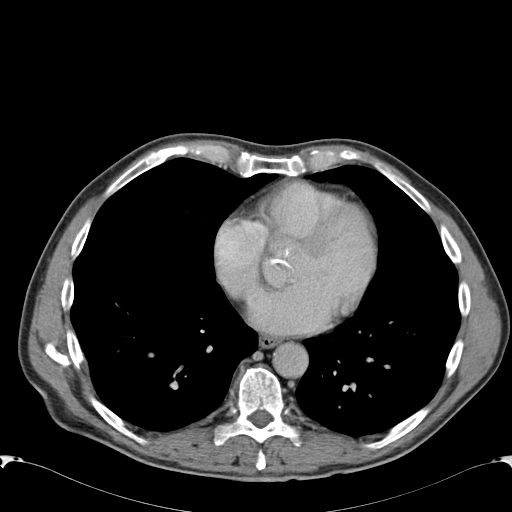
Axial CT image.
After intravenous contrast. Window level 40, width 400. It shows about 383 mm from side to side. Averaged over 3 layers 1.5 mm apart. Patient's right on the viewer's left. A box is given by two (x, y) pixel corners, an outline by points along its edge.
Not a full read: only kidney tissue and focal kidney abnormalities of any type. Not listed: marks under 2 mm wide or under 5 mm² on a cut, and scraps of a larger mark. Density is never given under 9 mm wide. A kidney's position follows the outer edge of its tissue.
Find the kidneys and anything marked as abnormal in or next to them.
No kidney is on this slice, which lies roughly 8 cm above the level of the kidneys.